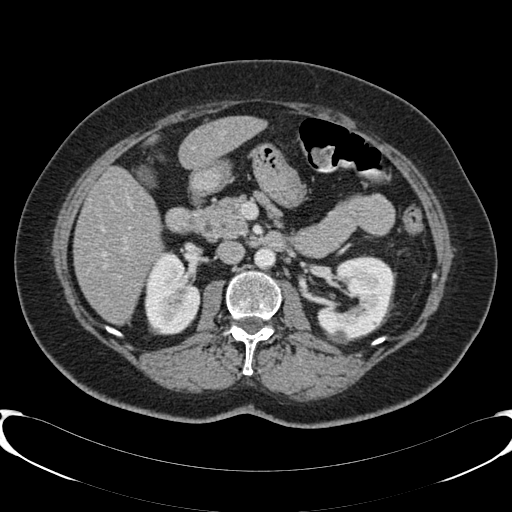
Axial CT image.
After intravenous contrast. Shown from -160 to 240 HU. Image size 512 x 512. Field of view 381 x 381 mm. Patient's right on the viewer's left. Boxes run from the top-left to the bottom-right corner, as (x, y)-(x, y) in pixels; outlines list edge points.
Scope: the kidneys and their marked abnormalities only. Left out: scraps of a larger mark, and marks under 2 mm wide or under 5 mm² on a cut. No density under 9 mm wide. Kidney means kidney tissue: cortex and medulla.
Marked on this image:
Right kidney tissue: outline (164, 254) (173, 254) (179, 259) (181, 264) (183, 265) (184, 276) (187, 278) (187, 284) (194, 286) (196, 289) (198, 289) (200, 296) (199, 308) (191, 323) (187, 327) (182, 329) (180, 332) (174, 334) (164, 334) (160, 332) (159, 328) (154, 328) (151, 322) (149, 321) (148, 314) (146, 313) (146, 297) (148, 296) (149, 278) (151, 277) (152, 270) (156, 262). Left kidney tissue: outline (356, 258) (375, 258) (382, 261) (385, 265) (390, 267) (392, 281) (394, 276) (394, 285) (392, 286) (386, 316) (383, 318) (382, 323) (374, 331) (368, 333) (367, 335) (364, 335) (363, 337) (359, 337) (355, 341) (347, 344) (347, 339) (349, 338) (347, 334) (343, 330) (340, 329) (337, 330) (334, 333) (327, 333) (327, 331) (321, 326) (320, 322) (318, 321) (318, 312) (321, 309) (328, 309) (336, 313) (348, 313) (359, 307) (359, 299) (351, 296) (348, 287) (340, 280) (339, 276) (337, 275) (337, 267) (341, 263), cut through its interpolar region.
- 10 by 7 mm focal abnormality of the right kidney, posterolateral part, at (147, 323)-(161, 336).
- Focal abnormality of the left kidney, posteromedial part, 16 by 11 mm, at (326, 328)-(350, 345); about 30 HU inside, hypodense to the adjacent parenchyma (160 HU).